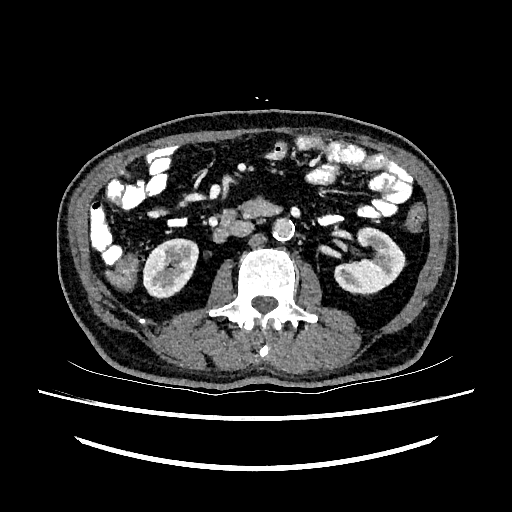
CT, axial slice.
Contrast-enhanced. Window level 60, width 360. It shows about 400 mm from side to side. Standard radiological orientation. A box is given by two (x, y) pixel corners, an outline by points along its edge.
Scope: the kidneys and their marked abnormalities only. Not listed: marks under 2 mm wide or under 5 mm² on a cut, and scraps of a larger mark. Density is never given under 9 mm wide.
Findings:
The right renal parenchyma is at (141, 236)-(200, 298), cut through its lower pole. Left kidney (332, 225)-(407, 297), at the level of its mid portion.
No abnormality is recorded in either kidney on this cut.